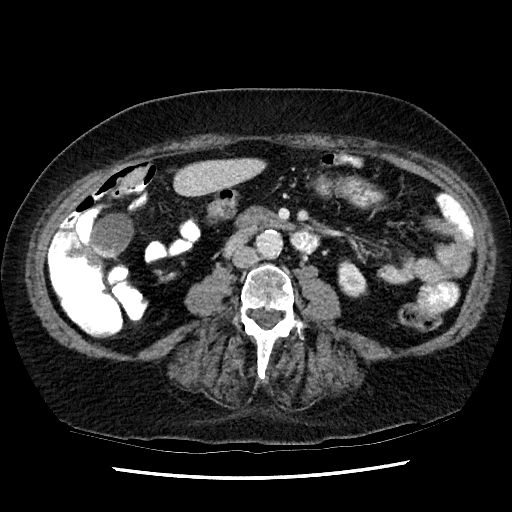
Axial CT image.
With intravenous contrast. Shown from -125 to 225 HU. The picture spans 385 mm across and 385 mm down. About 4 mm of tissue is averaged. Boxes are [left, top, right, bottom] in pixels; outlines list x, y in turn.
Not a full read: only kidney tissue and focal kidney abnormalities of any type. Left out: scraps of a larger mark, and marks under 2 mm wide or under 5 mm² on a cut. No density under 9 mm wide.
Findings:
The right kidney is not seen on this cut. Left kidney tissue: outline [348, 263, 354, 264, 359, 269, 365, 279, 366, 287, 365, 292, 363, 294, 356, 296, 350, 296, 346, 294, 341, 288, 339, 282, 339, 269, 341, 266]; the slice crosses its lower pole.
No focal abnormality is marked in the left kidney on this image.